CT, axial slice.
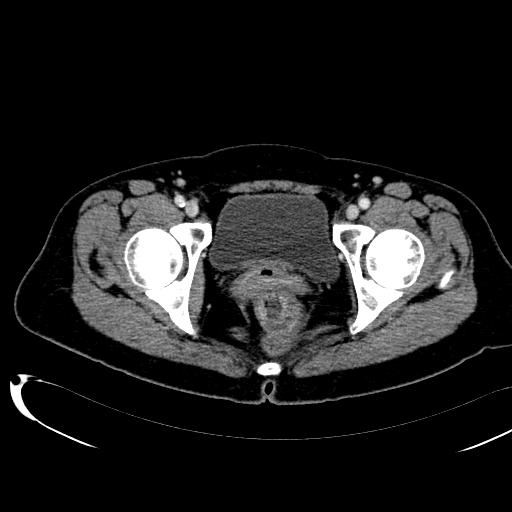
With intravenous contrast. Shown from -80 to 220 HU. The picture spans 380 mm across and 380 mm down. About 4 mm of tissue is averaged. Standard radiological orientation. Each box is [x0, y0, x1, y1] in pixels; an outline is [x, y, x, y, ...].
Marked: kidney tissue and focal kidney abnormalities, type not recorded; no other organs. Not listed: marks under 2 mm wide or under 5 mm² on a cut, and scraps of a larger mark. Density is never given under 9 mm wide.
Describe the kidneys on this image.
The slice lies below the level of the kidneys, by about 17 cm; no kidney tissue is cut.